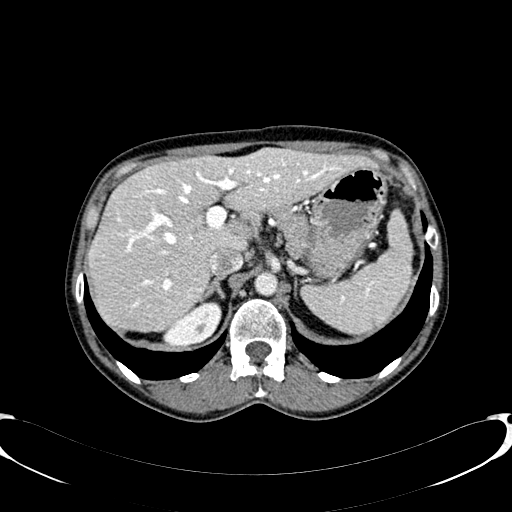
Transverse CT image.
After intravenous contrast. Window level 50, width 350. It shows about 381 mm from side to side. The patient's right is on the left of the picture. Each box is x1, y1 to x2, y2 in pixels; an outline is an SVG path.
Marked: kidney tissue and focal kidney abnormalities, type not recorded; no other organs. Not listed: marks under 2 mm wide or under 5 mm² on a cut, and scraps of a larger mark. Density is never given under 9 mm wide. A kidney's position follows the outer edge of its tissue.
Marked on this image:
The right renal parenchyma is at x1=162 y1=302 x2=223 y2=349; the slice crosses its upper pole. The left kidney ends at about this level.
No abnormality is recorded in the right kidney on this cut.